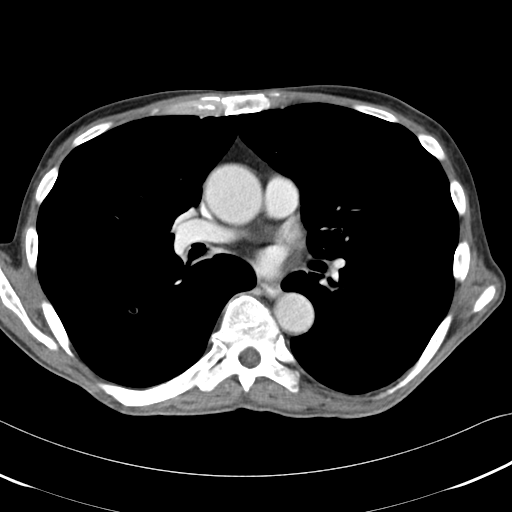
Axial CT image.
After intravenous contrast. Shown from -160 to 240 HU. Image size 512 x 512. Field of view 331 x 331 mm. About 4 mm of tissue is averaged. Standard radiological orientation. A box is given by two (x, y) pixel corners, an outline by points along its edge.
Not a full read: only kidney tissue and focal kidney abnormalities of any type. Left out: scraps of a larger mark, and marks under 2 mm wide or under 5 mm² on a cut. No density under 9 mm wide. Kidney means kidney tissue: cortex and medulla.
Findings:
The slice lies above the level of the kidneys, by roughly 11 cm; no kidney tissue is cut.